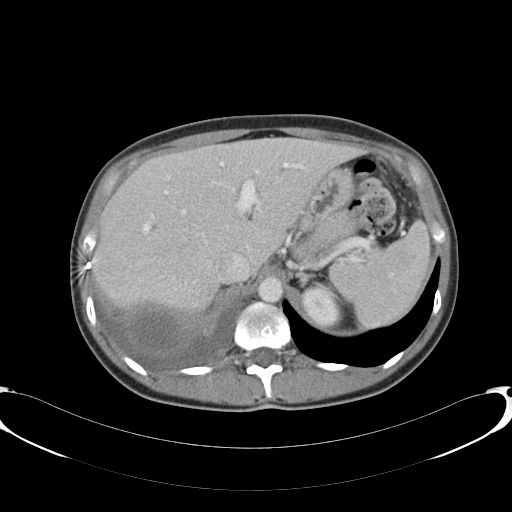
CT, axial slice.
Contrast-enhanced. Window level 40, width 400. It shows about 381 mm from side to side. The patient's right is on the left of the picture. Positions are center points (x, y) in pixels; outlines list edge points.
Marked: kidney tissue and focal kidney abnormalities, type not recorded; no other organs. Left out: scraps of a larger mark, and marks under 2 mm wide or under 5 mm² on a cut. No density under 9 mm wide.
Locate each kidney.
No right kidney on this image. Left kidney tissue: outline (310, 289) (325, 290) (332, 295) (340, 310) (340, 318) (336, 324) (334, 325) (317, 324) (306, 313) (304, 308) (304, 296) (306, 292).
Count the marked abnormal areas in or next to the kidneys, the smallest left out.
None.
No focal abnormality is marked in the left kidney on this image.